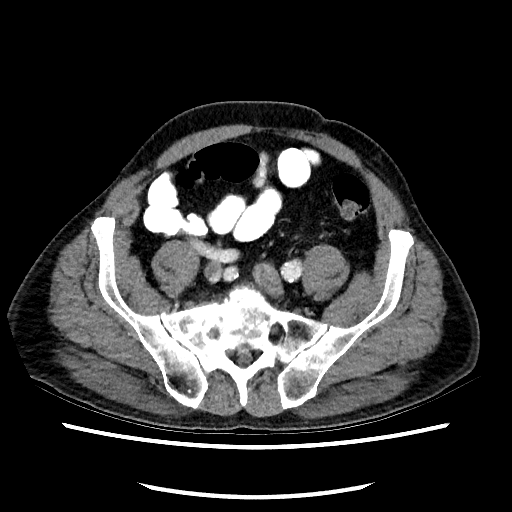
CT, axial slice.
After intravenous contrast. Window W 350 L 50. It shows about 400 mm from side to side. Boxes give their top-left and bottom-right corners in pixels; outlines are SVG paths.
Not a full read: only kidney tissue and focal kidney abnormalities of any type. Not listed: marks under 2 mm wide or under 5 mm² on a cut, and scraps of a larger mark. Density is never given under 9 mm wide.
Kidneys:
This slice is about 9 cm below the level of the kidneys and shows no kidney.